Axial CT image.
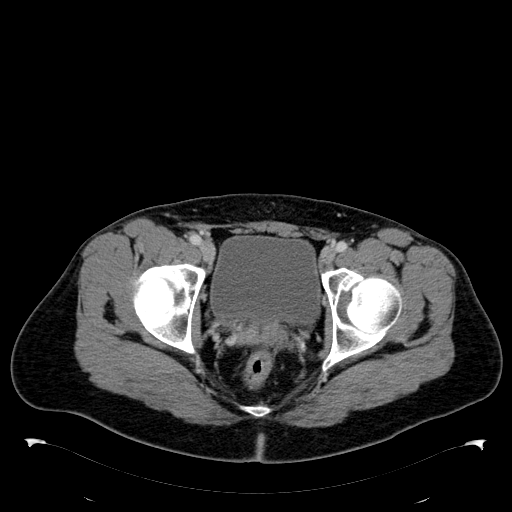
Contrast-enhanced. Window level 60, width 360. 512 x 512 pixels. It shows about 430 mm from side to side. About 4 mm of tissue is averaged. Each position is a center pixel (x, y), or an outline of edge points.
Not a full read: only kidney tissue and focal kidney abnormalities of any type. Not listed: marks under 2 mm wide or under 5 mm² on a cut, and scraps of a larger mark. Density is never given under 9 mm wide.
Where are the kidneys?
This slice is about 19 cm below the level of the kidneys and shows no kidney.
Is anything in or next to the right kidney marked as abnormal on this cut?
No.
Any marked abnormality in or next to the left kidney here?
No.